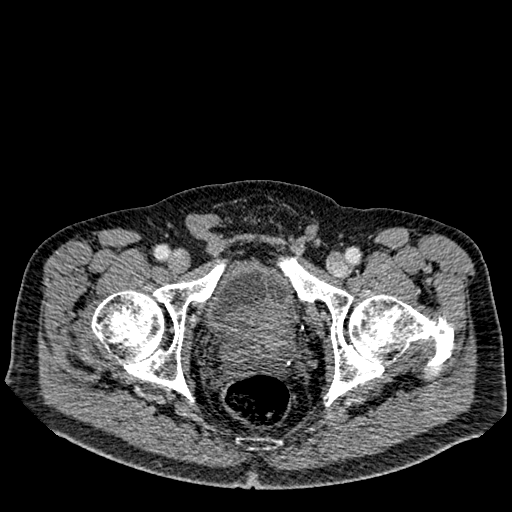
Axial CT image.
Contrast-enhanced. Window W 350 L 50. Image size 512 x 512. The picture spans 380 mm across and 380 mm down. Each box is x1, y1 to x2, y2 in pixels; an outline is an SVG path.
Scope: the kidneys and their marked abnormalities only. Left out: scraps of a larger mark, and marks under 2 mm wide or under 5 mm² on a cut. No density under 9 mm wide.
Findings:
This slice is about 16 cm below the level of the kidney and shows no kidney.